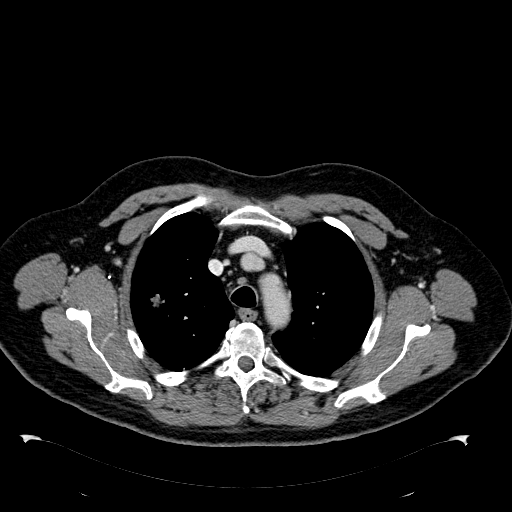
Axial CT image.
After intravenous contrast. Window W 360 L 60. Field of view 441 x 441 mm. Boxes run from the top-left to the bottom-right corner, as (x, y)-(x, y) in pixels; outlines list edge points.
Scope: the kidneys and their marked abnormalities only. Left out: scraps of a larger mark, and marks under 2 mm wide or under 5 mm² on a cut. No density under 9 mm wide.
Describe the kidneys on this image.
The slice lies above the level of the kidneys, by about 19 cm; no kidney tissue is cut.